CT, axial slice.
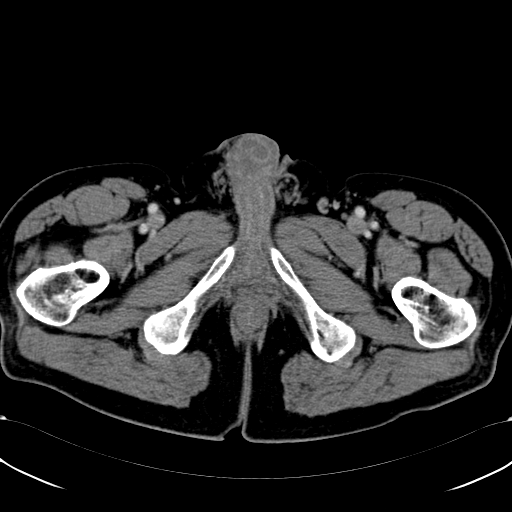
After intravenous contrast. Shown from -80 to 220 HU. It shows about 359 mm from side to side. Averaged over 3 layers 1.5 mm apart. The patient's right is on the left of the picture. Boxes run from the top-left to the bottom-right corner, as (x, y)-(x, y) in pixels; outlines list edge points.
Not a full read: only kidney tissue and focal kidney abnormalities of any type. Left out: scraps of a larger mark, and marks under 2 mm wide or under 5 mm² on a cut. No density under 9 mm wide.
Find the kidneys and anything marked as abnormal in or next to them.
This slice is roughly 21 cm below the level of the kidneys and shows no kidney.